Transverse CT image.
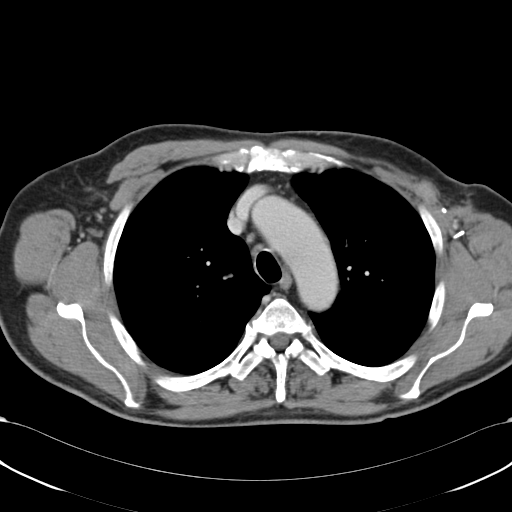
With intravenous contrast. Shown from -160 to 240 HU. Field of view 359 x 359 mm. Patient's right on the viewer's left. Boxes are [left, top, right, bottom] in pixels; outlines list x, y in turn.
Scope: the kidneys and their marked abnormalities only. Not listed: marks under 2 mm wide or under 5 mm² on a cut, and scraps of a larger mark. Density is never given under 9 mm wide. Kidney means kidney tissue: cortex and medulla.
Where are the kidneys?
The slice lies above the level of the kidneys, by roughly 22 cm; no kidney tissue is cut.
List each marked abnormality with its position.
None.